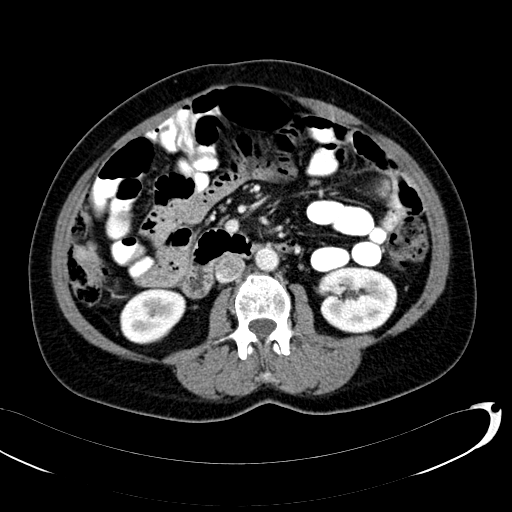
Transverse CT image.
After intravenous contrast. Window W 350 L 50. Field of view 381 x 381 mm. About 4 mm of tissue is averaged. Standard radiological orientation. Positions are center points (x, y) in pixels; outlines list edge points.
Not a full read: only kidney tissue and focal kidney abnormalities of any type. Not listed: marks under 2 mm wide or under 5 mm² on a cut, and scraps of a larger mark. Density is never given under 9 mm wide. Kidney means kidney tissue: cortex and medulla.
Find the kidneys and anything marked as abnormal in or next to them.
Right kidney tissue: outline (149, 289) (172, 291) (179, 294) (183, 297) (184, 300) (184, 313) (183, 316) (179, 319) (179, 321) (159, 340) (150, 341) (149, 343) (136, 343) (135, 341) (129, 340) (122, 331) (122, 312) (124, 311) (125, 306) (134, 297), cut through its lower third. Left kidney tissue: outline (352, 267) (367, 268) (379, 271) (380, 273) (386, 275) (395, 286) (396, 302) (394, 310) (392, 311) (390, 317) (380, 327) (373, 329) (372, 331) (343, 331) (342, 329) (337, 328) (329, 323) (323, 313) (321, 312) (321, 305) (327, 296) (339, 296) (341, 300) (344, 302) (354, 302) (358, 300) (360, 296) (367, 292) (363, 289) (351, 289) (356, 287) (344, 285) (337, 286) (337, 289) (329, 290) (327, 293) (321, 292) (320, 282) (329, 273) (328, 272).
No focal abnormality is marked in either kidney on this image.